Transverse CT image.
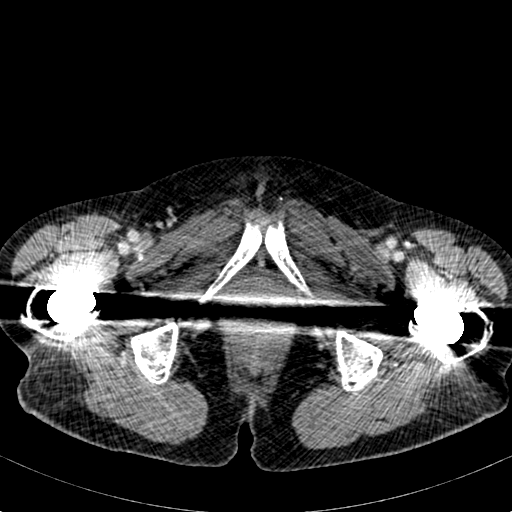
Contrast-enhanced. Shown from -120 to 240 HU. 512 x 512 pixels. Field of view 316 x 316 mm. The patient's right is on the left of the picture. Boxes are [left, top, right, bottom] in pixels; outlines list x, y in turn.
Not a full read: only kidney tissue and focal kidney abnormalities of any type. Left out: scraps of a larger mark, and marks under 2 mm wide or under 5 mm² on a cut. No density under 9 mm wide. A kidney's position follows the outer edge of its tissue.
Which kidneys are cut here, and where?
This slice is roughly 21 cm below the level of the kidneys and shows no kidney.
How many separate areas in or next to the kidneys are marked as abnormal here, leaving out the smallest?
None.